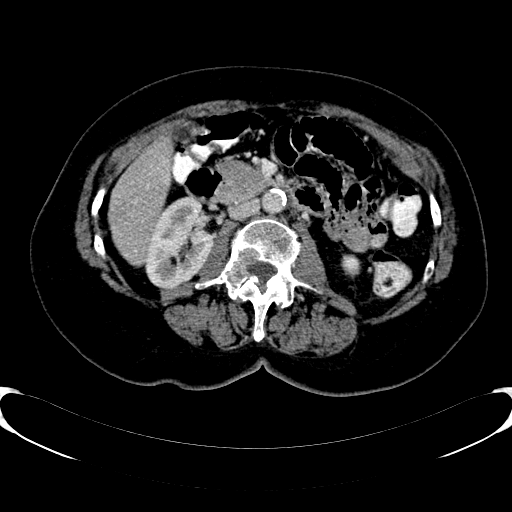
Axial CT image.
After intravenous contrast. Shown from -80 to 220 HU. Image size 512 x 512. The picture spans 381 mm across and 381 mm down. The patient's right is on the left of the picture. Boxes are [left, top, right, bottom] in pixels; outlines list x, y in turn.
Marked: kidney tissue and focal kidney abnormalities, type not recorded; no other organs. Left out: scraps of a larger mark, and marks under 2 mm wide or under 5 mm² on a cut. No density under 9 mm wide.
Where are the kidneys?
Right kidney tissue: [145, 196, 216, 290]. Left kidney [341, 254, 362, 277]; the slice crosses its lower pole.
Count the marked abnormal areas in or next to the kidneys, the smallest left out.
None.
No lesion is recorded in either kidney on this cut.